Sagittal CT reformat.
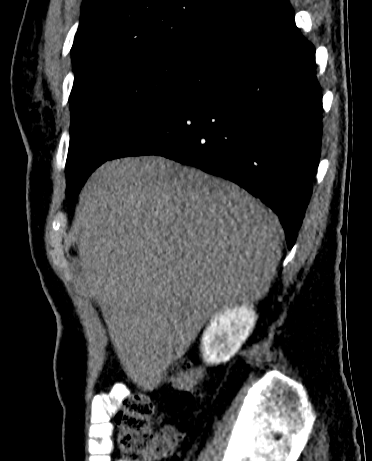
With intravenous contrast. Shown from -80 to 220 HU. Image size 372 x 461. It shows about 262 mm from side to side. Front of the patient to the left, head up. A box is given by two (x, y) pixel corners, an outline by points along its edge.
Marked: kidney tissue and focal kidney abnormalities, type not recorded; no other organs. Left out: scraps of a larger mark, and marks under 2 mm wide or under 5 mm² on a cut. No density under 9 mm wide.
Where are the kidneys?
Right kidney (199, 304)-(258, 364).
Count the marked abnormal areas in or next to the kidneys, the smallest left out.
None.
The right kidney shows no marked abnormality here.